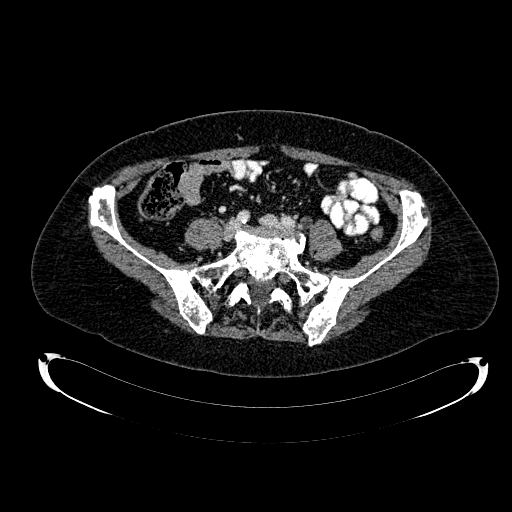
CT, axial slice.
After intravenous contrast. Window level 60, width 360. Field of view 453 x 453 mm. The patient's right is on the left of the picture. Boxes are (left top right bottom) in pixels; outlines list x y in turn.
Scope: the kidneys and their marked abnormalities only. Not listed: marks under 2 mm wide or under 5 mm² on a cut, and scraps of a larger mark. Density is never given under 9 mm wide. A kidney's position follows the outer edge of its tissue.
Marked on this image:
No kidney is on this slice, which lies about 4 cm below the level of the kidneys.